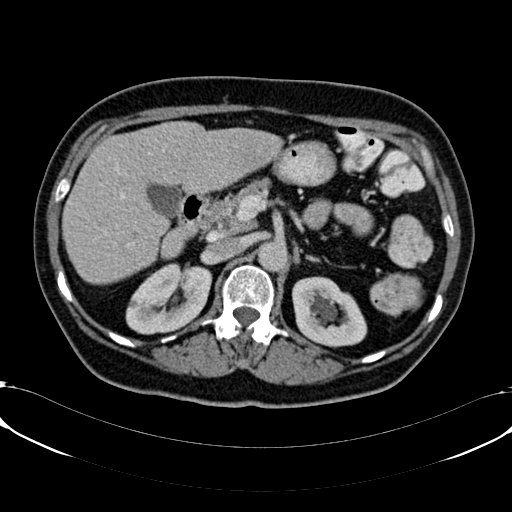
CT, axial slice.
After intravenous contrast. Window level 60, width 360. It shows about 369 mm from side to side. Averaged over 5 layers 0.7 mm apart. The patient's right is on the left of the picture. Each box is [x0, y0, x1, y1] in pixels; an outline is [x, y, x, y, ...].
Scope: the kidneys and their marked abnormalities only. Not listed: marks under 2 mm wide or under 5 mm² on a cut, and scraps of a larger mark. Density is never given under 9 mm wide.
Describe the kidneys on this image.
Right kidney tissue: outline [173, 264, 179, 266, 180, 275, 183, 278, 186, 276, 187, 270, 190, 268, 202, 267, 209, 271, 211, 275, 211, 289, 209, 291, 209, 295, 205, 306, 200, 313, 185, 327, 173, 332, 148, 335, 132, 330, 127, 325, 126, 311, 129, 304, 133, 307, 135, 307, 138, 304, 135, 300, 132, 300, 134, 294, 141, 285, 154, 273, 165, 266]. Left kidney tissue: outline [311, 277, 325, 277, 333, 281, 342, 292, 348, 293, 358, 304, 367, 327, 367, 333, 362, 341, 352, 346, 328, 347, 310, 340, 300, 331, 295, 316, 292, 289, 299, 280].
- Right renal lesion, at [130, 299, 139, 308]; only its edge is cut here.
The left kidney shows no marked lesion here.